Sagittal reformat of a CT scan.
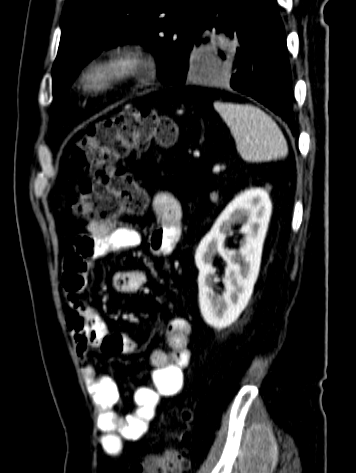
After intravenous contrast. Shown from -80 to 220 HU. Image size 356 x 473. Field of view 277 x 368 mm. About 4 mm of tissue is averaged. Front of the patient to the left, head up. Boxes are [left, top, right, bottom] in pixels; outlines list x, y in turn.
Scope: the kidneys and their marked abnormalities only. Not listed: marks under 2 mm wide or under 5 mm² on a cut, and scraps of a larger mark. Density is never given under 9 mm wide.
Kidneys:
Left kidney [193, 185, 275, 331].
The left kidney shows no marked lesion here.